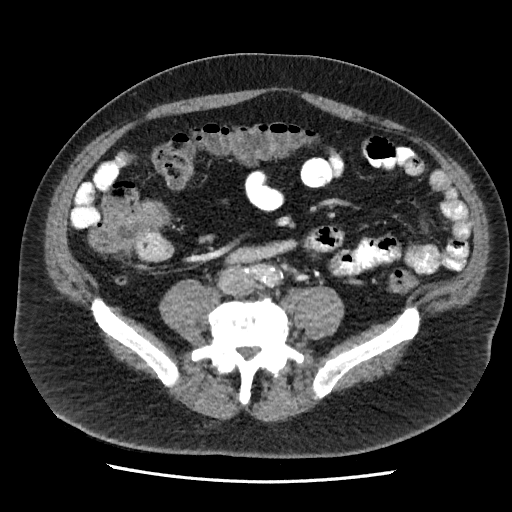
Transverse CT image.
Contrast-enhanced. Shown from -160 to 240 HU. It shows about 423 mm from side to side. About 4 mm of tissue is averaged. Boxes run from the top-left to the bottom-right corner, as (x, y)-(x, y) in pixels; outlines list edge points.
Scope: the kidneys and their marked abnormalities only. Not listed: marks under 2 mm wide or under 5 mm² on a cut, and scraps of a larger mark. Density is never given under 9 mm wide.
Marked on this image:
This slice is less than 3 cm below the level of the kidneys and shows no kidney.